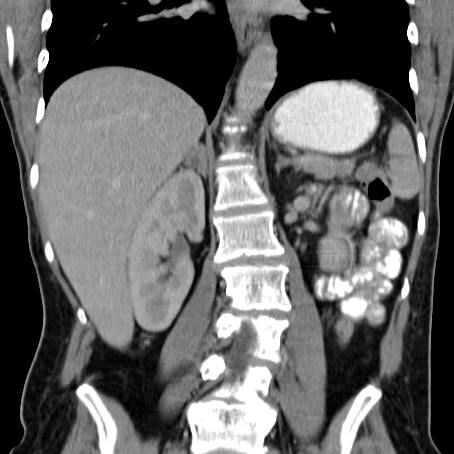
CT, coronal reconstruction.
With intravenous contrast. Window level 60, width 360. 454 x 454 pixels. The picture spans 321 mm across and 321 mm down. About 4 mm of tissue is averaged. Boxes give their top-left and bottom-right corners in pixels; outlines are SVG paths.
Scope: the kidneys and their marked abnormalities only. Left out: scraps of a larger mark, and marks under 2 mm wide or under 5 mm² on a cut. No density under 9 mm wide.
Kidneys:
Right kidney x1=126 y1=169 x2=207 y2=335. The left renal parenchyma is at x1=317 y1=214 x2=350 y2=271.
No focal lesion is recorded in either kidney on this cut.